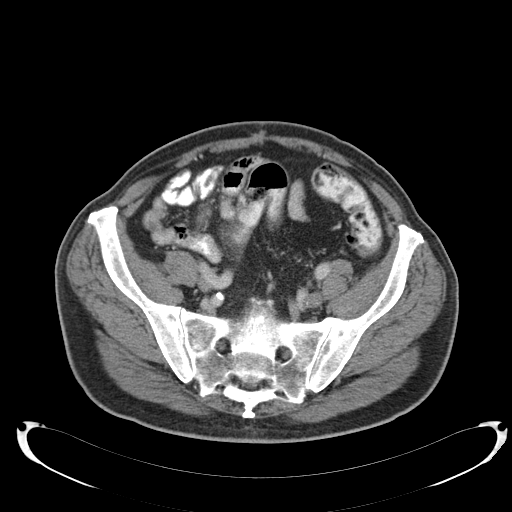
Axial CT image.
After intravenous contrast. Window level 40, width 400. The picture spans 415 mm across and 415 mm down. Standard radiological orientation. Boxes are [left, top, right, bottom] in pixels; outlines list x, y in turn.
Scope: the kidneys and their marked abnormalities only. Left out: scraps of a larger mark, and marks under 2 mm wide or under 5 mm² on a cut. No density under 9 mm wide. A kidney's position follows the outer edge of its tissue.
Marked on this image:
No kidney is on this slice, which lies about 8 cm below the level of the kidneys.